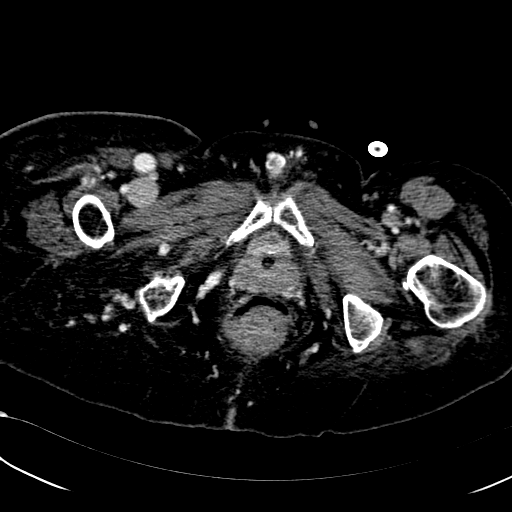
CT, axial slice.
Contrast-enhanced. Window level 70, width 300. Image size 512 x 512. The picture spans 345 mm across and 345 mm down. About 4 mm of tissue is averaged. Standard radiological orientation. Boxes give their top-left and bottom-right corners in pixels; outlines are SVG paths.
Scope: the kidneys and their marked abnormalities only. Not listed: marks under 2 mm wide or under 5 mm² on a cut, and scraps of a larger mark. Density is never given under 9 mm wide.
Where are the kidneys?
This slice is about 22 cm below the level of the kidney and shows no kidney.
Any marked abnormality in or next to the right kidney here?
No.
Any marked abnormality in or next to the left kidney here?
No.